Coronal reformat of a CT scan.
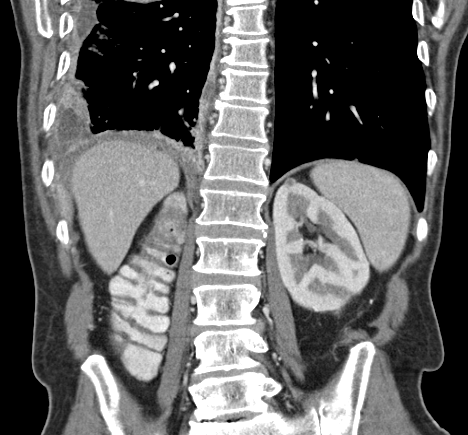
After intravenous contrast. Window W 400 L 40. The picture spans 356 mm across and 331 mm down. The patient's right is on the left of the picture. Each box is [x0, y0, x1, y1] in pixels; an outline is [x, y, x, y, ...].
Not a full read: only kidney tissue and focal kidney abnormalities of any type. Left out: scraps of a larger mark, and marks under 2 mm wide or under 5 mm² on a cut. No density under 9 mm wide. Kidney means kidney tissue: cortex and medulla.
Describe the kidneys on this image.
There is no right kidney. Left kidney [272, 178, 372, 314].
| Finding and side | Description | Size on this cut | Attenuation | Position |
|---|---|---|---|---|
| abnormality, left kidney | upper pole | 0.6 x 0.6 cm | - | [285, 177, 295, 187] |
| abnormality, left kidney | lateral lower pole | 1.2 x 0.7 cm | - | [336, 289, 354, 300] |